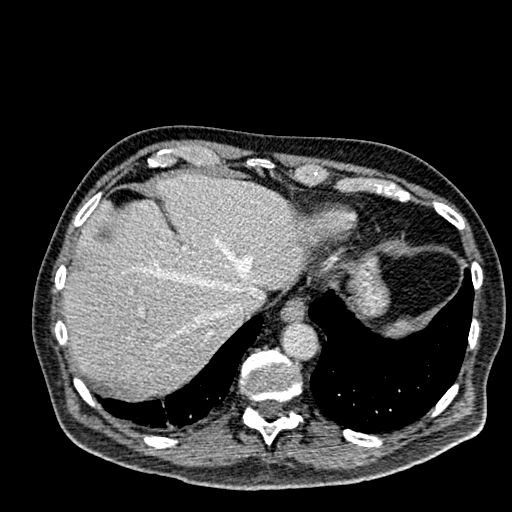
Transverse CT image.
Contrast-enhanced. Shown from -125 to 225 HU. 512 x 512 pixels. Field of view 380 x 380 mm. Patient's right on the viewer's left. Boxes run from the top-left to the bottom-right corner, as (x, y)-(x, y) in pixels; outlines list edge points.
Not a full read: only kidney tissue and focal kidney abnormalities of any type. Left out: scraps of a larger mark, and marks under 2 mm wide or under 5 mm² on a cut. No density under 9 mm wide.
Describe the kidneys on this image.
No kidney is on this slice, which lies about 5 cm above the level of the kidney.